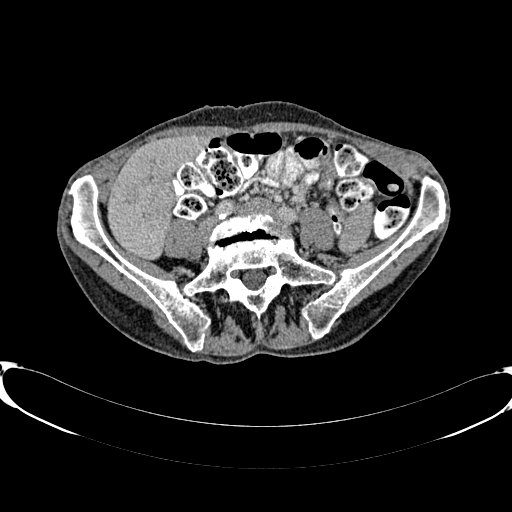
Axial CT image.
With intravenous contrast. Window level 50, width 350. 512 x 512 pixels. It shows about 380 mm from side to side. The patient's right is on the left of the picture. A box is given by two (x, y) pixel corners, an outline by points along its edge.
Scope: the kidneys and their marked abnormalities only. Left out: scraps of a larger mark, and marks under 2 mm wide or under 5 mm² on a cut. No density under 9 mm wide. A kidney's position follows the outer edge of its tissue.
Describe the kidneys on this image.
This slice is about 3 cm below the level of the kidneys and shows no kidney.